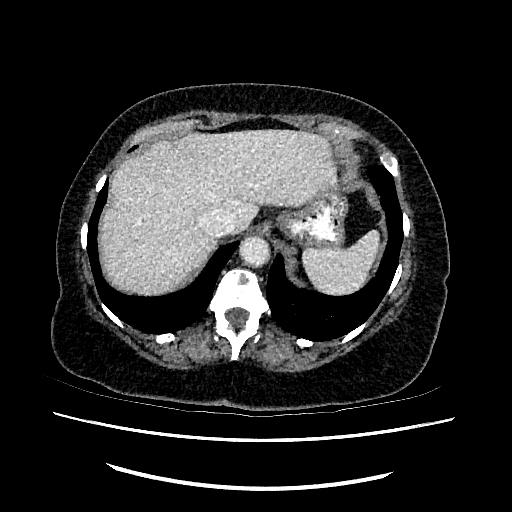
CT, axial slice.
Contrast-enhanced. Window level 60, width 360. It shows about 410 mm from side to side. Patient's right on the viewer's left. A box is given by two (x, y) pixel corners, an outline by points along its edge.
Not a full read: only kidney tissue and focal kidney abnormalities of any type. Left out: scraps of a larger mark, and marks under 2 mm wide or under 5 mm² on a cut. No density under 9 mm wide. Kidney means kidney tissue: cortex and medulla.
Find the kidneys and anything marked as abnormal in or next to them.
No kidney is on this slice, which lies roughly 3 cm above the level of the kidneys.